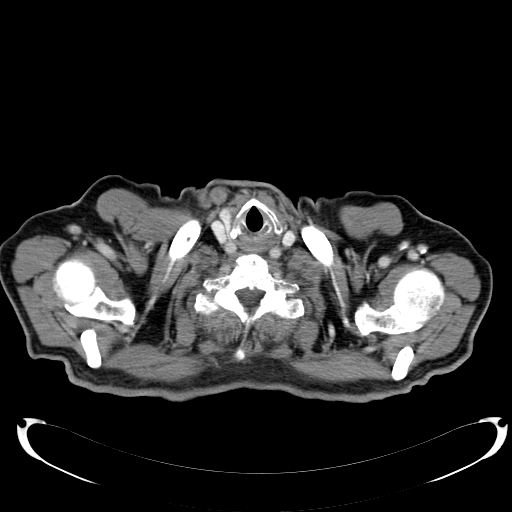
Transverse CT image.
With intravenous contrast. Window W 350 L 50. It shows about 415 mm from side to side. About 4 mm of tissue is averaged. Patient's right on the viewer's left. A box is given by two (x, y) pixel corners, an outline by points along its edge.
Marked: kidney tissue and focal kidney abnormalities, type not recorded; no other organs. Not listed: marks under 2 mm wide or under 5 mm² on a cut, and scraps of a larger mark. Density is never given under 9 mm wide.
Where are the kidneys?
The slice lies above the level of the kidneys, by about 31 cm; no kidney tissue is cut.
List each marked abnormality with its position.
None.